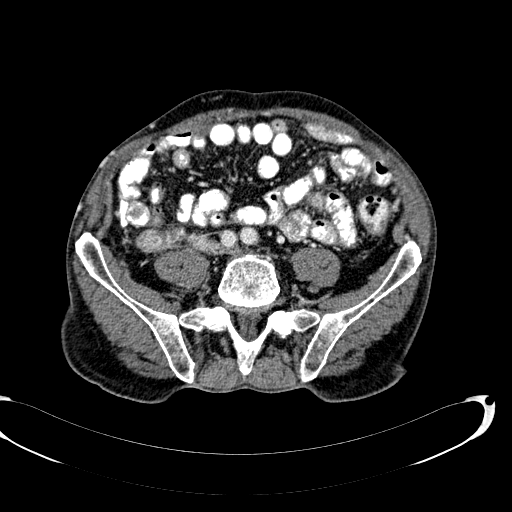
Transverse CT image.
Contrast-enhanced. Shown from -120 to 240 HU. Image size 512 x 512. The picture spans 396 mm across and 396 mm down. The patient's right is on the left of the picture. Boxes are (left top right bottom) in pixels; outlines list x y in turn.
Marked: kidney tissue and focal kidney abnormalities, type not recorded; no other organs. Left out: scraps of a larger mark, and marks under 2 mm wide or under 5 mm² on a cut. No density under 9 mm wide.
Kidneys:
No kidney is on this slice, which lies about 5 cm below the level of the kidney.